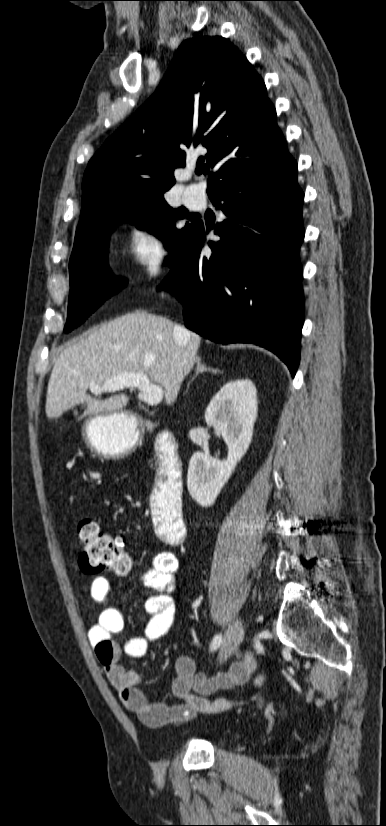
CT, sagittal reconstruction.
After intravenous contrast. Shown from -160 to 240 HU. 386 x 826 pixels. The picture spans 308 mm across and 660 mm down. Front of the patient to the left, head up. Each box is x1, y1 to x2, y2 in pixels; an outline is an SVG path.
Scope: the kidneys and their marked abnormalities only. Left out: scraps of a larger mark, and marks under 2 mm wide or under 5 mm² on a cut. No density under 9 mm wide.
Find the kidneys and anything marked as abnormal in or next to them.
Right kidney tissue: outline M239 377H248L254 383L257 389L258 413L254 423L252 441L247 452L243 455L233 470L232 475L224 484L222 490L215 499L213 505L204 509L194 501L192 495L189 492V462L192 459L193 454L202 449H207L211 456L218 458L220 460H223L227 457L228 448L225 445V442L222 437L210 426H208L205 422V412L207 410L210 400L220 390L223 385Z.
The right kidney shows no marked focal abnormality here.